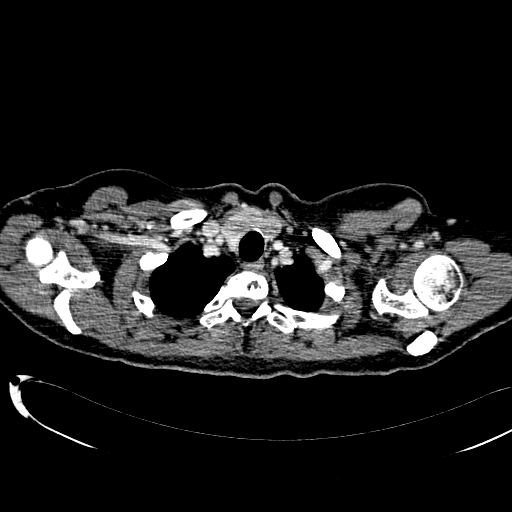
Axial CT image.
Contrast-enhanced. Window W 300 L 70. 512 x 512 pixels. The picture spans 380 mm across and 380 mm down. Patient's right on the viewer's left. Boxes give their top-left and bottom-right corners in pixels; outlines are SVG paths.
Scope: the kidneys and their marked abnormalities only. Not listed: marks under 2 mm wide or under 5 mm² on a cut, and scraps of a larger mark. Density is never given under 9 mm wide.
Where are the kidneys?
The slice lies above the level of the kidneys, by roughly 24 cm; no kidney tissue is cut.
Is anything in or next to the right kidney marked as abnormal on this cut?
No.
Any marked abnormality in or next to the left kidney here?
No.